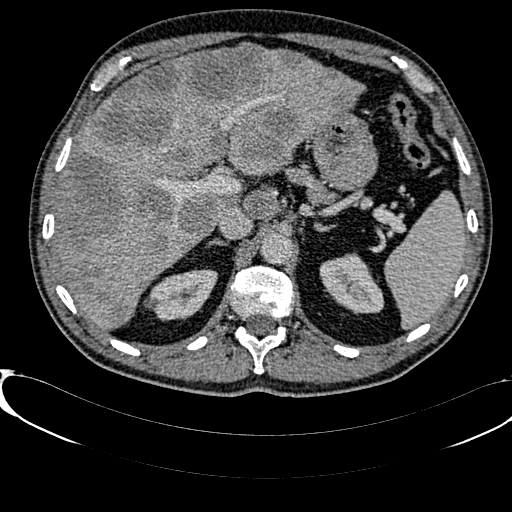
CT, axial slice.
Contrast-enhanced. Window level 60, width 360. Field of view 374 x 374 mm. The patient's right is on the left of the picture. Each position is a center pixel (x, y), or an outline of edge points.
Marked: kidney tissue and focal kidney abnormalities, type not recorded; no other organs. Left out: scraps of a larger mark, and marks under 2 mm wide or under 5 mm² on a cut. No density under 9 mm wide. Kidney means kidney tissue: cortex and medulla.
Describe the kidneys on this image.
Right kidney tissue: outline (194, 270) (211, 270) (216, 272) (216, 282) (207, 300) (204, 302) (200, 309) (194, 312) (194, 314) (191, 316) (186, 318) (170, 320) (160, 319) (157, 316) (155, 310) (153, 309) (155, 306) (155, 303) (158, 304) (159, 302) (156, 299) (152, 299) (149, 297) (153, 287) (158, 285) (164, 279) (171, 277) (172, 275) (184, 274) (185, 272), at the level of its upper pole. Left kidney tissue: outline (348, 255) (359, 256) (366, 263) (371, 277) (374, 279) (376, 285) (379, 287) (382, 293) (383, 307) (381, 311) (375, 313) (356, 313) (350, 311) (343, 305) (337, 303) (337, 301) (331, 296) (329, 291) (324, 286) (322, 278) (320, 277) (320, 266) (326, 261), at the level of its upper pole.
- Focal abnormality of the right kidney, at center (151, 302); seen only at its margin on this cut.
The left kidney shows no marked focal abnormality here.